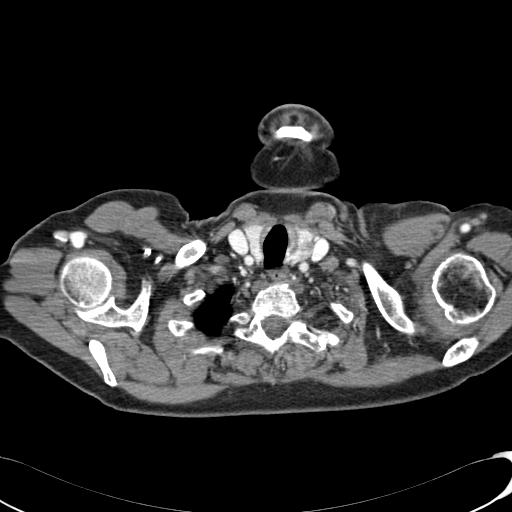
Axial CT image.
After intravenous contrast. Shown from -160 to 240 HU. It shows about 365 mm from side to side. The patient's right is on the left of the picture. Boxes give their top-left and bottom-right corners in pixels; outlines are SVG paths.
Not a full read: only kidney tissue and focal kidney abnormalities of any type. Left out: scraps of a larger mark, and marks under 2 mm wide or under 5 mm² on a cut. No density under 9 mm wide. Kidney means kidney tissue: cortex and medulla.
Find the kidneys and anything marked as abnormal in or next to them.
No kidney is on this slice, which lies roughly 24 cm above the level of the kidneys.